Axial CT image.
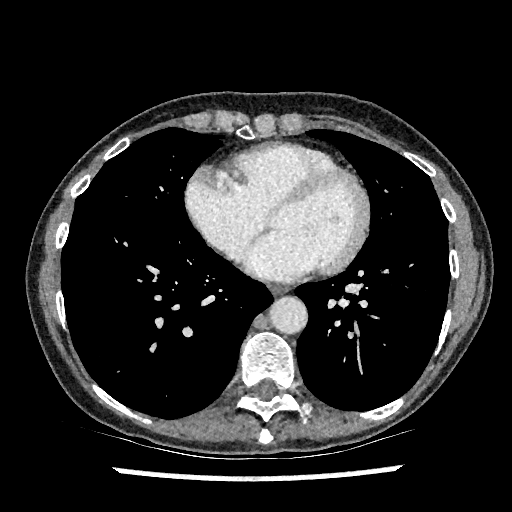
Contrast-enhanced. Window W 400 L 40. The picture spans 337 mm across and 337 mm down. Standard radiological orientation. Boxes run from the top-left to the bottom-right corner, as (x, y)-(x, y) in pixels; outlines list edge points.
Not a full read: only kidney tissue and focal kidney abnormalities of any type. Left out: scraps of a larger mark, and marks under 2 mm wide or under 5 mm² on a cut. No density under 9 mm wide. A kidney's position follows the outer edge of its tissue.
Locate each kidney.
No kidney is on this slice, which lies roughly 9 cm above the level of the kidneys.
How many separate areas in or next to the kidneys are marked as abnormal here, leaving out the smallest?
None.